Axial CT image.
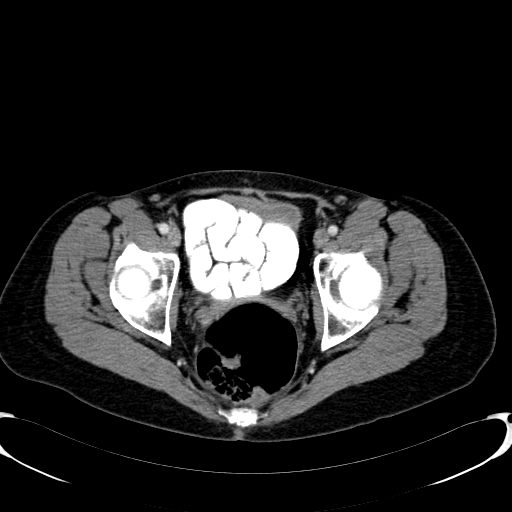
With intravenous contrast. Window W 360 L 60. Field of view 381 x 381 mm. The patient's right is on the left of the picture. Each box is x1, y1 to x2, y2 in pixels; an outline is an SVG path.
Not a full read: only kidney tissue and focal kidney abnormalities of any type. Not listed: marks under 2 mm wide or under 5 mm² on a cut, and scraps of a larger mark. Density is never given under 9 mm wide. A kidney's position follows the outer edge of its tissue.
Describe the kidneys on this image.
This slice is about 16 cm below the level of the kidneys and shows no kidney.